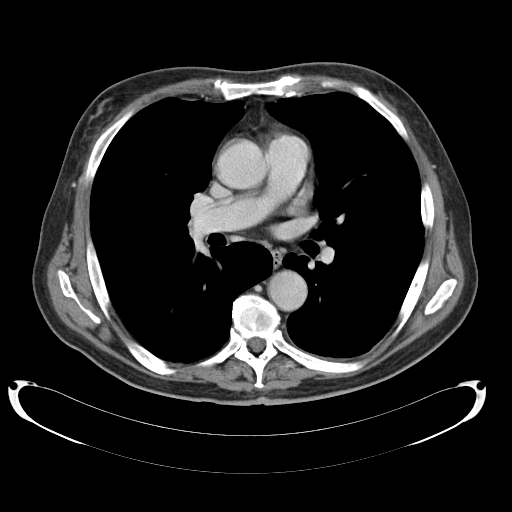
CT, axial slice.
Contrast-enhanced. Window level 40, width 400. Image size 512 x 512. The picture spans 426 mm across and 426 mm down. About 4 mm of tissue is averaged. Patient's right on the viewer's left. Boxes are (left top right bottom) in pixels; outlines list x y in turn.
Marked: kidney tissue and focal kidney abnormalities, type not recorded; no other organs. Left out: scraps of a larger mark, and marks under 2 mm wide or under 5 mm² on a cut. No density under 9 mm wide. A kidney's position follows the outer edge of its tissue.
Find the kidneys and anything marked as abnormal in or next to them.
No kidney is on this slice, which lies roughly 13 cm above the level of the kidneys.